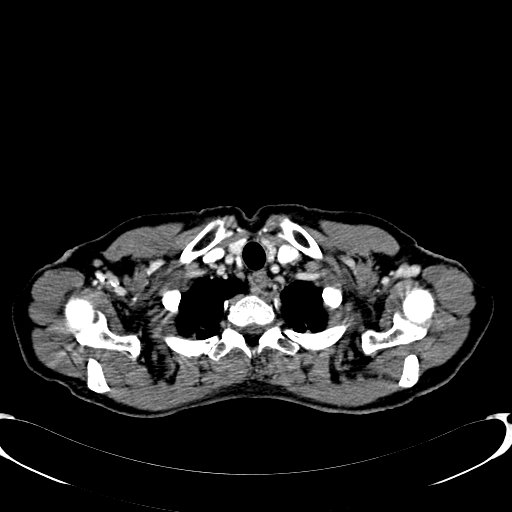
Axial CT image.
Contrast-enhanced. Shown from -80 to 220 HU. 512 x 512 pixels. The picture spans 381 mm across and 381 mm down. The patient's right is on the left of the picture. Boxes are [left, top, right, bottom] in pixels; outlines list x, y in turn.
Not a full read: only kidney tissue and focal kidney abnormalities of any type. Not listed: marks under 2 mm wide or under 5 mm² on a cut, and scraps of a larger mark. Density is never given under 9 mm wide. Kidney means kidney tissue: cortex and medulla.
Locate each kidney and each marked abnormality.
This slice is roughly 27 cm above the level of the kidneys and shows no kidney.